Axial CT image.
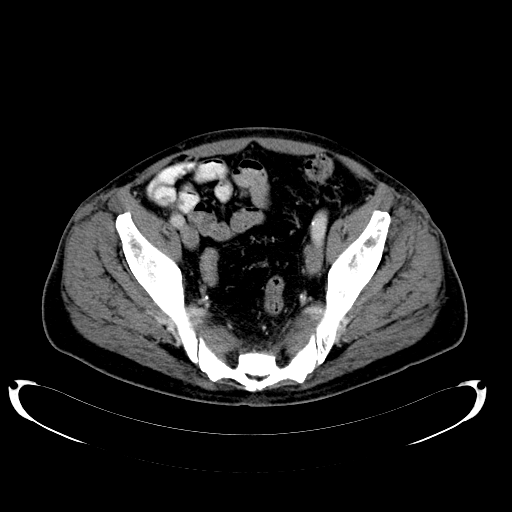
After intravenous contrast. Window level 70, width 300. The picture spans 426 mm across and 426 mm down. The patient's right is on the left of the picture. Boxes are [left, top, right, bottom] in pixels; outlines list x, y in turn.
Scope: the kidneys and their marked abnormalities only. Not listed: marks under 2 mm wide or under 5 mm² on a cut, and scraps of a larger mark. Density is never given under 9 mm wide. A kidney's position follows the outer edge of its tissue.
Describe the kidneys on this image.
No kidney is on this slice, which lies about 11 cm below the level of the kidneys.